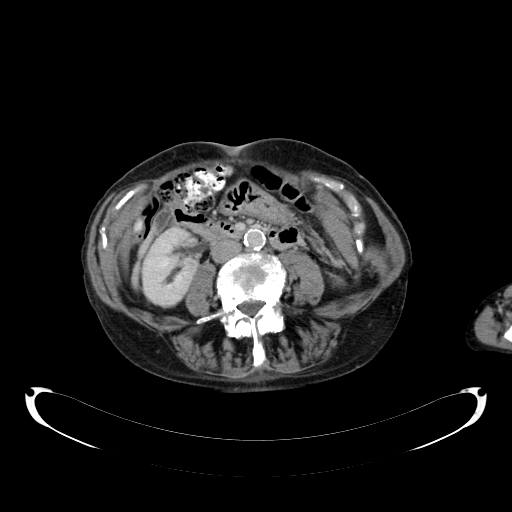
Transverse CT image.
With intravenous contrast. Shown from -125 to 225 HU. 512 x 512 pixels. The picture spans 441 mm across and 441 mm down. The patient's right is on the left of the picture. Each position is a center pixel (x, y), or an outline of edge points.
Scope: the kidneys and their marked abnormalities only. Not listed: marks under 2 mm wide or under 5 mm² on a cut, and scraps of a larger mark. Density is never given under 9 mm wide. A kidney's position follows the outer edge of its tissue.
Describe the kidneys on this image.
Right kidney tissue: outline (171, 227) (182, 228) (192, 233) (188, 245) (187, 240) (180, 248) (175, 249) (172, 252) (172, 254) (174, 256) (178, 256) (182, 260) (187, 259) (188, 256) (190, 258) (194, 258) (197, 260) (198, 266) (192, 279) (191, 285) (181, 302) (173, 307) (166, 308) (151, 303) (144, 296) (142, 287) (142, 268) (146, 255) (150, 250) (153, 242) (158, 236). Left kidney tissue: center (339, 282).
No focal abnormality is marked in either kidney on this image.